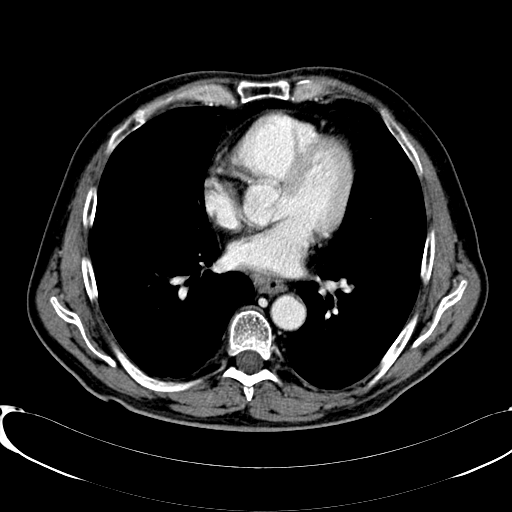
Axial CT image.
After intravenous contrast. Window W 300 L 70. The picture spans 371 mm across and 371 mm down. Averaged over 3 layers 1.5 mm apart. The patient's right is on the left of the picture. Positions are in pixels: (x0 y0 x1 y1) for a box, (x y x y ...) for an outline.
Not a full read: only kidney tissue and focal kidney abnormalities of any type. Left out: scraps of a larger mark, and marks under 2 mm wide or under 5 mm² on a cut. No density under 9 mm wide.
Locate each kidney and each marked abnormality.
No kidney is on this slice, which lies about 11 cm above the level of the kidneys.